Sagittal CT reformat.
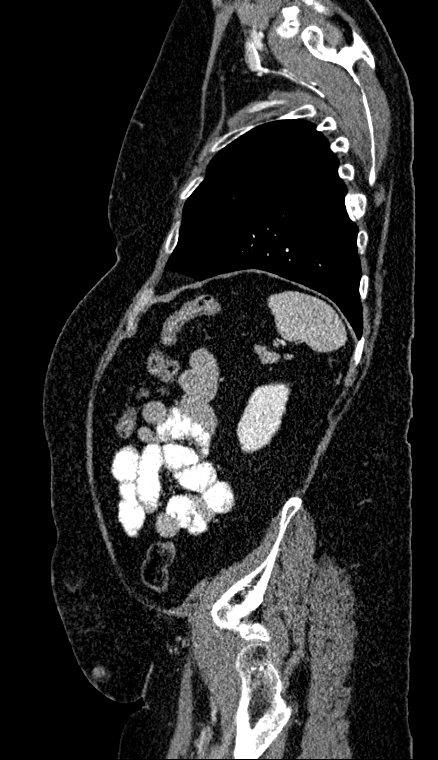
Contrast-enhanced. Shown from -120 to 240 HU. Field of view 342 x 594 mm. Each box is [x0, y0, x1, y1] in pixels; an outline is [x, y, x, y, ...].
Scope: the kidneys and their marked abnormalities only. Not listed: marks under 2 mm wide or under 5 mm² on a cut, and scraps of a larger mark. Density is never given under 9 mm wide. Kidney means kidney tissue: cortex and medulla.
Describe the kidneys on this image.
The left renal parenchyma is at [236, 384, 290, 453].
The left kidney shows no marked focal lesion here.